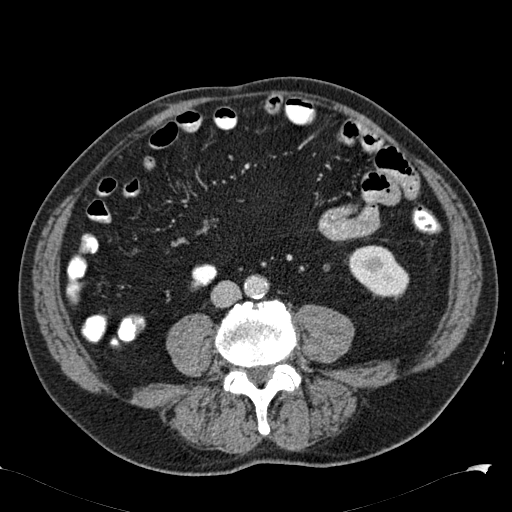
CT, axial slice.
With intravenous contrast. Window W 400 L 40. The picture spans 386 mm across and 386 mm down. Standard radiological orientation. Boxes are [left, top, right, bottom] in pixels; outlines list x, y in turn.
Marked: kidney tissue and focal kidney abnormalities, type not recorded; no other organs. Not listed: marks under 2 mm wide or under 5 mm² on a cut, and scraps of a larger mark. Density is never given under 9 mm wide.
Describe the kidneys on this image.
No right kidney on this image. Left kidney tissue: outline [369, 245, 377, 245, 378, 247, 386, 248, 388, 251, 393, 253, 395, 260, 409, 273, 409, 285, 407, 286, 405, 292, 401, 296, 377, 296, 376, 294, 370, 292, 364, 285, 359, 283, 355, 279, 352, 272, 350, 271, 349, 259, 353, 252, 359, 248, 368, 247], at the level of its lower pole.
The left kidney shows no marked focal abnormality here.